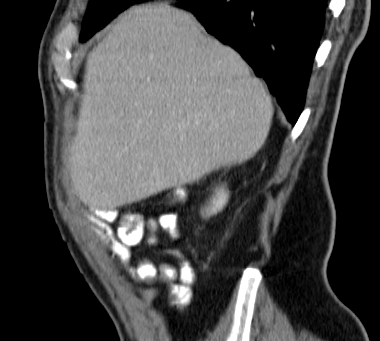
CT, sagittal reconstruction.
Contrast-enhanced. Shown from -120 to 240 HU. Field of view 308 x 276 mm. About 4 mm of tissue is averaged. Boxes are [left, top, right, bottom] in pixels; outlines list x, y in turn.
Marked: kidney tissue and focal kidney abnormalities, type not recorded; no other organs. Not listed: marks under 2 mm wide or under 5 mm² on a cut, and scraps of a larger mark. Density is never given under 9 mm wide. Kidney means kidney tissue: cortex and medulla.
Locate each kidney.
Right kidney tissue: [204, 186, 228, 215].
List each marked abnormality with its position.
No focal abnormality is marked in the right kidney on this image.